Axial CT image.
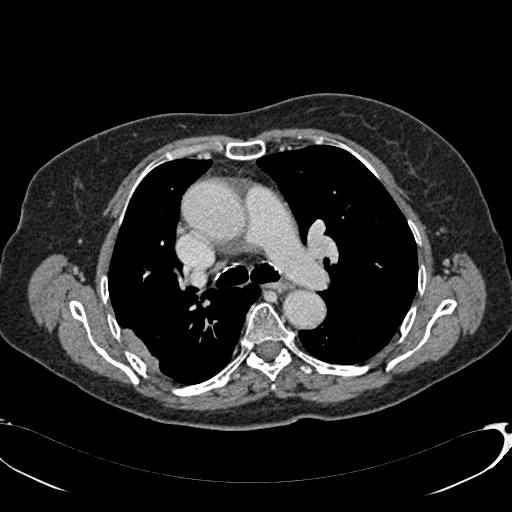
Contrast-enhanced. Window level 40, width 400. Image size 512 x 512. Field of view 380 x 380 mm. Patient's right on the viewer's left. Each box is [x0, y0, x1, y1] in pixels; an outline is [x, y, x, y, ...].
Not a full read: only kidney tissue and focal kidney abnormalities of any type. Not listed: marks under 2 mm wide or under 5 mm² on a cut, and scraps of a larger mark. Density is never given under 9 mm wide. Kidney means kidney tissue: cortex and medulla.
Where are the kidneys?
No kidney is on this slice, which lies about 17 cm above the level of the kidneys.
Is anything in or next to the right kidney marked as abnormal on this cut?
No.
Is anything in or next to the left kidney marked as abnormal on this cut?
No.